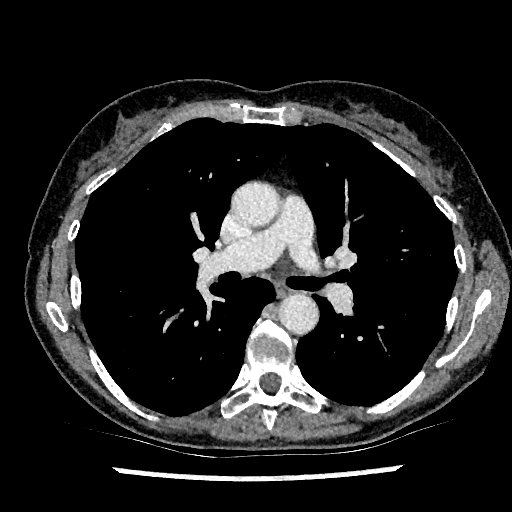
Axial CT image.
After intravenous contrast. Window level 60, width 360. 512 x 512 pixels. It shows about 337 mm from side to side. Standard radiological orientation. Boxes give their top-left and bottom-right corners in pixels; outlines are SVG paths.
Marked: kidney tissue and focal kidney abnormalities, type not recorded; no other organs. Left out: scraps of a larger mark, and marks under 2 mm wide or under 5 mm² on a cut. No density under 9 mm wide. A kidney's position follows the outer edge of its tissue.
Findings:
No kidney is on this slice, which lies about 15 cm above the level of the kidneys.